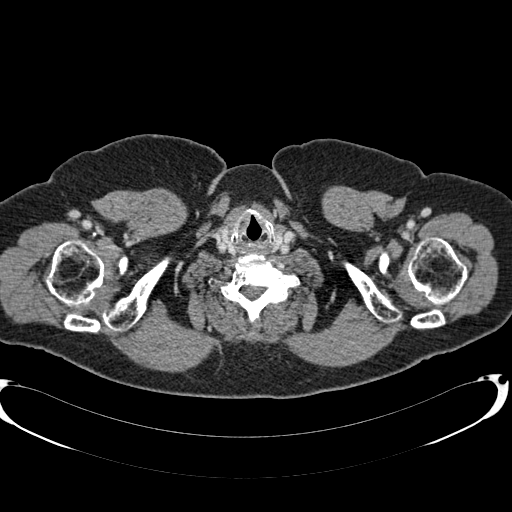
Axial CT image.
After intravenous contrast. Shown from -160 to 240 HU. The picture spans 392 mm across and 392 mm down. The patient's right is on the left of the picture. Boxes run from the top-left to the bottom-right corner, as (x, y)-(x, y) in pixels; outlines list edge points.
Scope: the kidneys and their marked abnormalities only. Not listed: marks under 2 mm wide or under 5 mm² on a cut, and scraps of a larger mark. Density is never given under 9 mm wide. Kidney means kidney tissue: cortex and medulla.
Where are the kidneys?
No kidney is on this slice, which lies roughly 24 cm above the level of the kidneys.
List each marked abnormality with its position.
None.